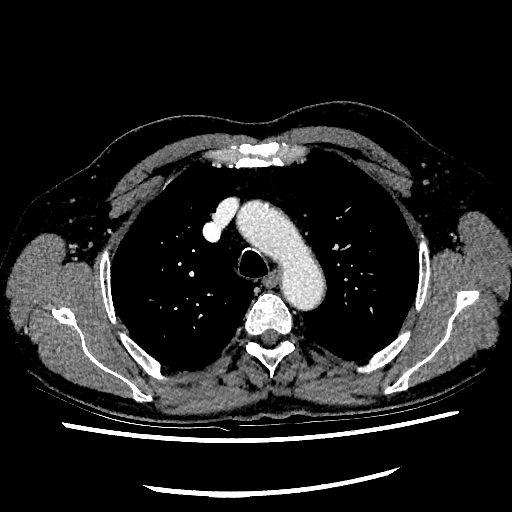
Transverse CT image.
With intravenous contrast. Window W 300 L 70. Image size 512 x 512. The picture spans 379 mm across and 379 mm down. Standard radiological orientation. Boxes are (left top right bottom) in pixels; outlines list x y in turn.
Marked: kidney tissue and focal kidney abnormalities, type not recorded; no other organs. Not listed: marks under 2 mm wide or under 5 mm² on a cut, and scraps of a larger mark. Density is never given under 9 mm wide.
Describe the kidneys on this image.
This slice is about 21 cm above the level of the kidneys and shows no kidney.